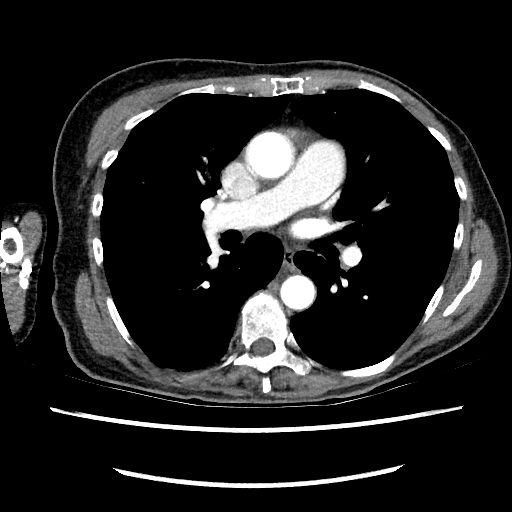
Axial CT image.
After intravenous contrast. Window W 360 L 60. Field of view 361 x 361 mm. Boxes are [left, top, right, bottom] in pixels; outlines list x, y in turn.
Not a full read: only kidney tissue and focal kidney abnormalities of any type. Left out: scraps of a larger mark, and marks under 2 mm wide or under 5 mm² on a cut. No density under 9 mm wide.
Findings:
This slice is about 10 cm above the level of the kidneys and shows no kidney.